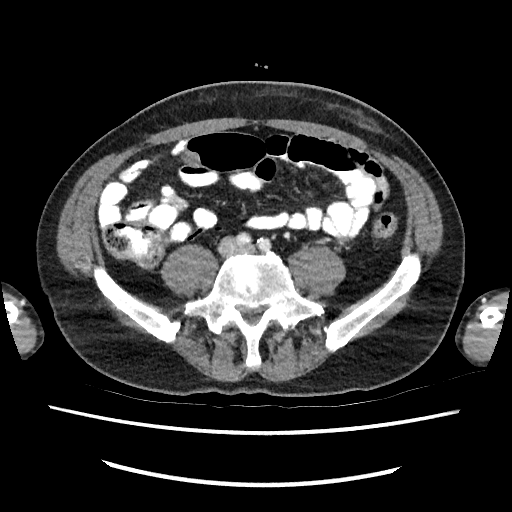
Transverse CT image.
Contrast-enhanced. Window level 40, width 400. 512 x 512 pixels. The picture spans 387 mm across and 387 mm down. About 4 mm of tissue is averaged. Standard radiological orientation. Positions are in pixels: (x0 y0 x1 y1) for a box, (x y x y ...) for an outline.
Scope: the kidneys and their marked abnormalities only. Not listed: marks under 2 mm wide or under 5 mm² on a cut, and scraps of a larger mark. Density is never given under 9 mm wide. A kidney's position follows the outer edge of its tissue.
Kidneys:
The slice lies below the level of the kidney, by about 5 cm; no kidney tissue is cut.